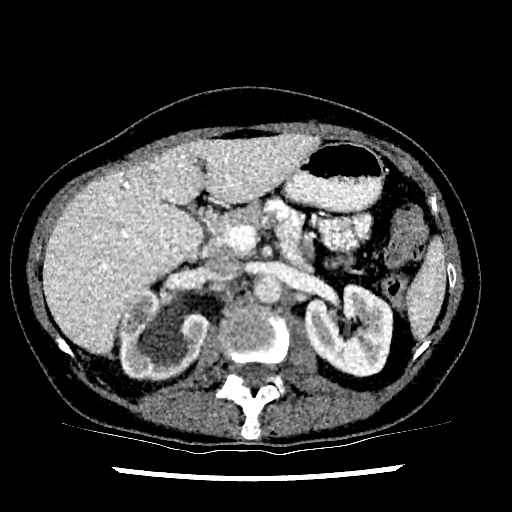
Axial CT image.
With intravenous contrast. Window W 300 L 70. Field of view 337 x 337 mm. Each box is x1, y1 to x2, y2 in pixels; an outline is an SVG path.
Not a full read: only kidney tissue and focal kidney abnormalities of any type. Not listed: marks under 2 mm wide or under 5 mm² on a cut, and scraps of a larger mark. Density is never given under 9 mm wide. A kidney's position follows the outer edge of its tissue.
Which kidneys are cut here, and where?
Right kidney tissue: x1=118 y1=290 x2=210 y2=382. The left renal parenchyma is at x1=303 y1=282 x2=395 y2=379, at the level of its interpolar region.
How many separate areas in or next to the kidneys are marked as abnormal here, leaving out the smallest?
None.
No focal abnormality is marked in either kidney on this image.